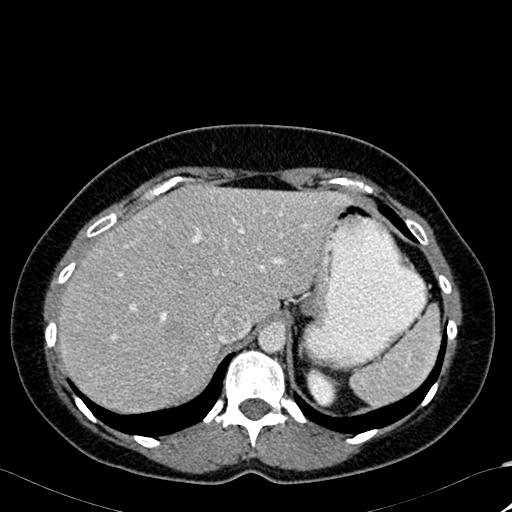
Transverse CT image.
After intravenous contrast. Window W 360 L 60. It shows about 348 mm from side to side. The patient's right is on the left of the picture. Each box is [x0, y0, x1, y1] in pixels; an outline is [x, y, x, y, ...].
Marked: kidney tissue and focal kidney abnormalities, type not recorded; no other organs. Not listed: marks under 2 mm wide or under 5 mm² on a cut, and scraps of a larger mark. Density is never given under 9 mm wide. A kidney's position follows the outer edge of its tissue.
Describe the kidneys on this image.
The right kidney is not seen on this cut. Left kidney tissue: outline [312, 372, 317, 372, 329, 378, 334, 382, 336, 393, 334, 400, 330, 405, 323, 405, 319, 403, 313, 396, 309, 386, 309, 375], cut through its upper pole.
The left kidney shows no marked focal lesion here.